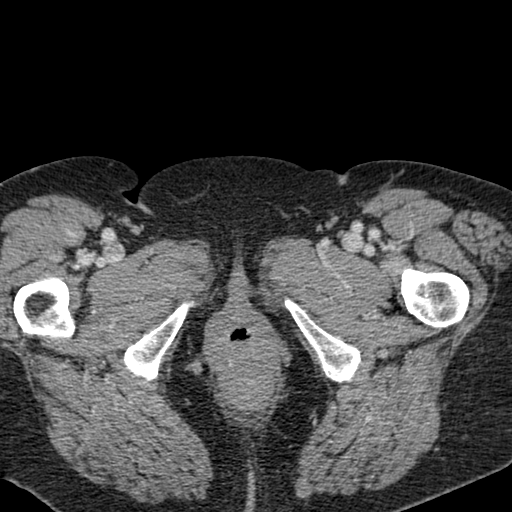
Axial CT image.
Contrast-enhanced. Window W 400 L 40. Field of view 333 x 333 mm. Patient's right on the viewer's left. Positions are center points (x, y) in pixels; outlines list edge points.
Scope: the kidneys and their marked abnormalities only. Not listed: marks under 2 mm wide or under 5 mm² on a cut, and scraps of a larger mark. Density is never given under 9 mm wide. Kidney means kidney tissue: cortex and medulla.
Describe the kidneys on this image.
No kidney is on this slice, which lies roughly 21 cm below the level of the kidneys.